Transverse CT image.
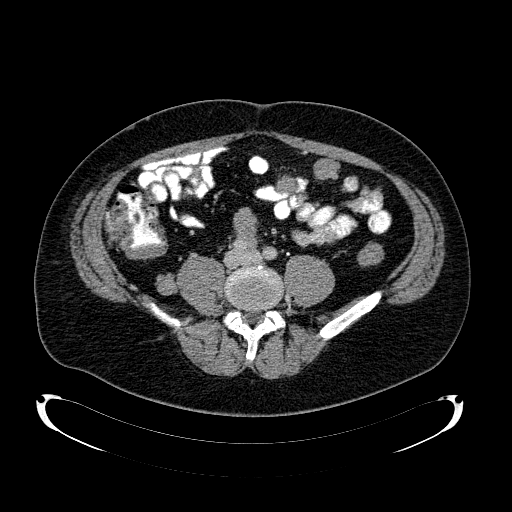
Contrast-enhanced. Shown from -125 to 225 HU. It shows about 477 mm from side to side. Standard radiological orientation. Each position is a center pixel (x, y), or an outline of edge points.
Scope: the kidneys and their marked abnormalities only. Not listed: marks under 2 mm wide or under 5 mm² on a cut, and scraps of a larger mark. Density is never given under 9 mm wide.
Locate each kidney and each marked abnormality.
The slice lies below the level of the kidneys, by about 5 cm; no kidney tissue is cut.